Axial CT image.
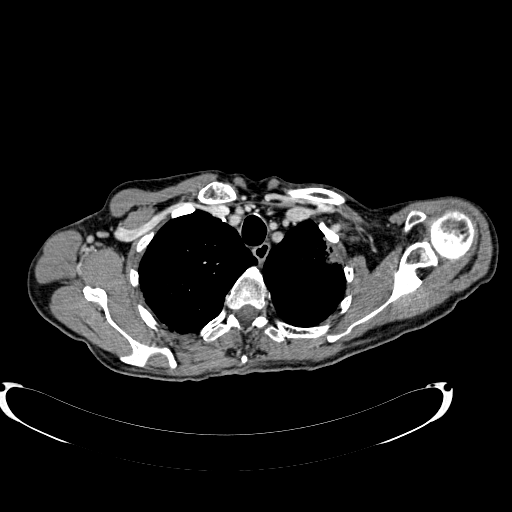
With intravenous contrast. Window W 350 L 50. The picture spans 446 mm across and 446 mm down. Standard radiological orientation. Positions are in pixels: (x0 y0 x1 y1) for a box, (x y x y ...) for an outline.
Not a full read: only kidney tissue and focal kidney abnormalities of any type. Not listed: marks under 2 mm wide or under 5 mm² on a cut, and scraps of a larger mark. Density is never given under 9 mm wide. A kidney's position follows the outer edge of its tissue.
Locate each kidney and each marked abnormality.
No kidney is on this slice, which lies about 26 cm above the level of the kidneys.